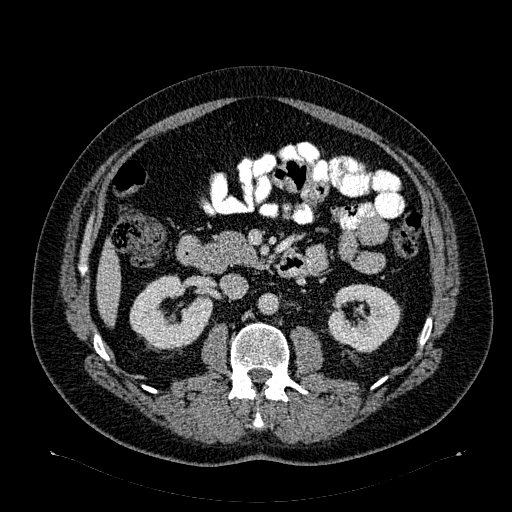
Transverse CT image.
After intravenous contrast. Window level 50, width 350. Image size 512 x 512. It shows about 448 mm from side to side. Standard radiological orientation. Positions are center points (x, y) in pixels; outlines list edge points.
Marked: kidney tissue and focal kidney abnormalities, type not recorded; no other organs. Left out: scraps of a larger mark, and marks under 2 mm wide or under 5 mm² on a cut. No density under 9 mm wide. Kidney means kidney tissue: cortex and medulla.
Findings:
Right kidney tissue: outline (163, 277) (177, 277) (181, 280) (181, 287) (179, 288) (181, 291) (173, 297) (170, 296) (164, 299) (160, 305) (161, 314) (165, 321) (173, 325) (178, 326) (182, 321) (183, 312) (197, 299) (208, 298) (213, 303) (213, 311) (211, 312) (210, 317) (201, 333) (190, 344) (183, 346) (181, 349) (160, 349) (157, 346) (151, 345) (147, 343) (131, 325) (130, 312) (137, 297) (152, 282), cut through its interpolar region. Left kidney tissue: outline (353, 285) (369, 285) (371, 287) (377, 287) (383, 290) (393, 299) (400, 311) (399, 320) (394, 332) (385, 339) (377, 348) (372, 349) (370, 351) (355, 349) (337, 341) (329, 328) (330, 315) (334, 312) (342, 312) (344, 318) (350, 323) (352, 327) (357, 328) (365, 318) (370, 308) (364, 301) (350, 301) (336, 307) (336, 295) (338, 291) (345, 287).
No lesion is recorded in either kidney on this cut.